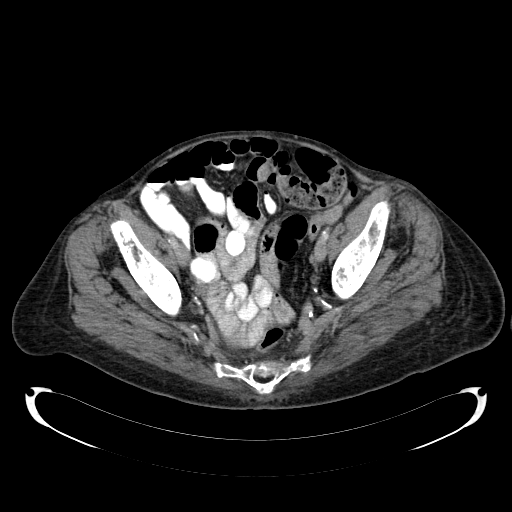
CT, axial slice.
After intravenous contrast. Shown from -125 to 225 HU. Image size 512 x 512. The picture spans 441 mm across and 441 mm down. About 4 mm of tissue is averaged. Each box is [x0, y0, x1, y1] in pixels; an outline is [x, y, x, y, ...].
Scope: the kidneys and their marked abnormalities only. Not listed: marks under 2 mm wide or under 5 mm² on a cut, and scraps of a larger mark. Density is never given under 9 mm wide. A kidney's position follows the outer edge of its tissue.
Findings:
The slice lies below the level of the kidneys, by about 6 cm; no kidney tissue is cut.